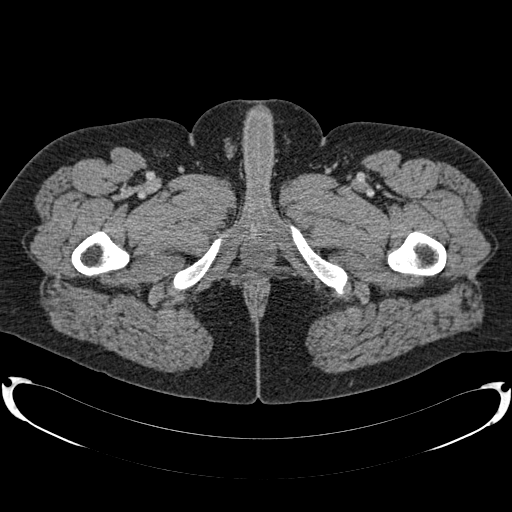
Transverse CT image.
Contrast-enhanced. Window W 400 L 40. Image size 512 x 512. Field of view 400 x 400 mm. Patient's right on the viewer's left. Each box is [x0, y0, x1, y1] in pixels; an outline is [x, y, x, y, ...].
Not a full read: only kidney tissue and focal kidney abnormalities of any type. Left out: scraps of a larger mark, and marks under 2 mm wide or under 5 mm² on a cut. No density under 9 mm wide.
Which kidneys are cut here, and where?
The slice lies below the level of the kidneys, by roughly 26 cm; no kidney tissue is cut.
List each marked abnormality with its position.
None.